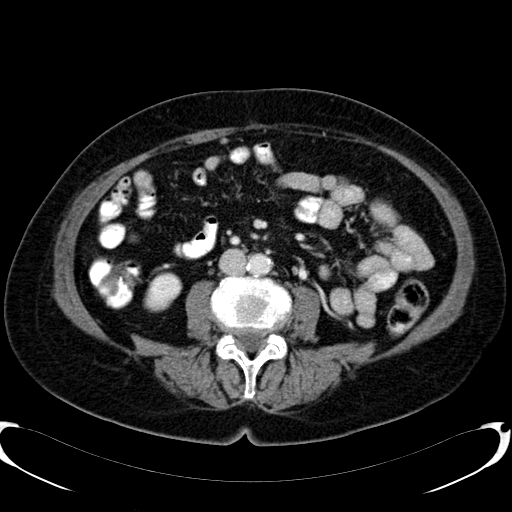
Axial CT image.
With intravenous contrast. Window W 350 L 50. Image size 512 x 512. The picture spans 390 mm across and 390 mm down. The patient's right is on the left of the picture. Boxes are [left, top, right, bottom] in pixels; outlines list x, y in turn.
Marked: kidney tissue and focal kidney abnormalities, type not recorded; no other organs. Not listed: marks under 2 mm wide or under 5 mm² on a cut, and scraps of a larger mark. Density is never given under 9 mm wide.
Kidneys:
The right renal parenchyma is at [144, 271, 183, 313]; the slice crosses its lower third. No left kidney on this image.
No focal abnormality is marked in the right kidney on this image.